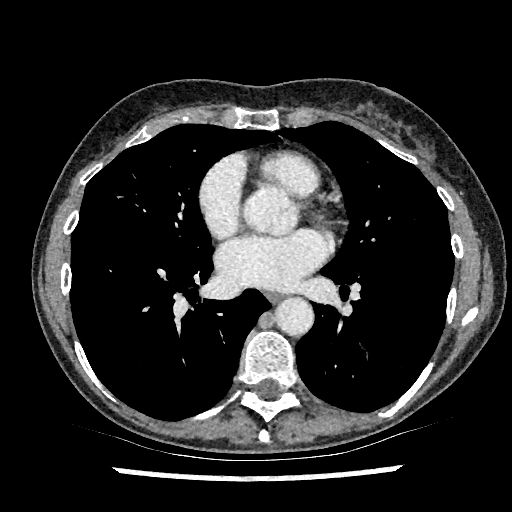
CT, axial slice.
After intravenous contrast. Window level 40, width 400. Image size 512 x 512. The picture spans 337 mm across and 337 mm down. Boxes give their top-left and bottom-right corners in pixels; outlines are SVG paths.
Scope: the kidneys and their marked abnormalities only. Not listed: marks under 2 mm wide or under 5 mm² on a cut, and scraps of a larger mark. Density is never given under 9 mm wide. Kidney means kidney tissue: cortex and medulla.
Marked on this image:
This slice is roughly 11 cm above the level of the kidneys and shows no kidney.